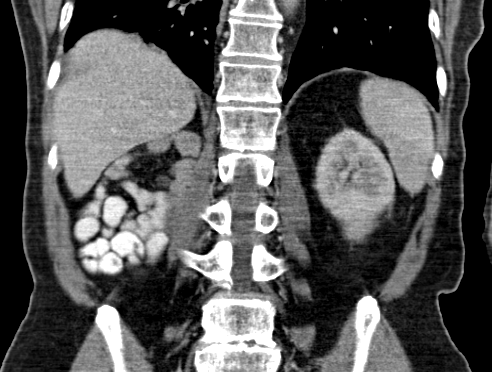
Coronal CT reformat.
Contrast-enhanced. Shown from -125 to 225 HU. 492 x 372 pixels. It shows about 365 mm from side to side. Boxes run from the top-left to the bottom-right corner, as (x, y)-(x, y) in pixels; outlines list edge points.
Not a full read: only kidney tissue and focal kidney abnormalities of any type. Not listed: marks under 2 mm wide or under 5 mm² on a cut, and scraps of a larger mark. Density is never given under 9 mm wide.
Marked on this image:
No right kidney on this image. Left kidney tissue: outline (346, 128) (355, 130) (372, 142) (379, 149) (392, 170) (395, 182) (395, 199) (393, 204) (370, 230) (368, 235) (362, 240) (353, 240) (349, 238) (345, 233) (341, 223) (323, 204) (316, 187) (317, 168) (325, 147) (333, 137).
The left kidney shows no marked lesion here.